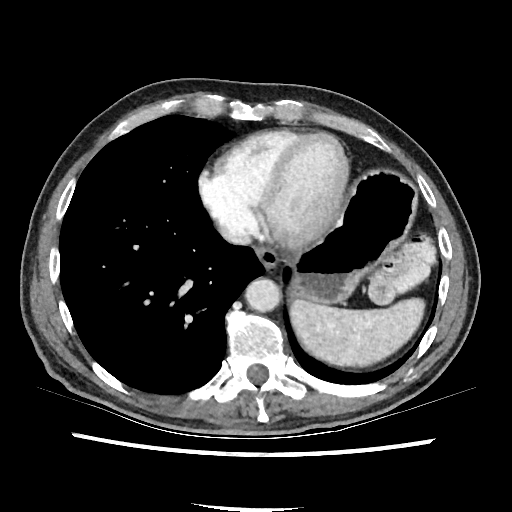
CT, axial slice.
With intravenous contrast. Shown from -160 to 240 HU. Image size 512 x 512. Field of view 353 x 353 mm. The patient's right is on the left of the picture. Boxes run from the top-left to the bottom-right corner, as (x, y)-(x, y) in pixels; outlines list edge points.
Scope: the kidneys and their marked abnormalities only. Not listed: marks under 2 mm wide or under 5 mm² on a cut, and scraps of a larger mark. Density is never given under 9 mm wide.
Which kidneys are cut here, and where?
No kidney is on this slice, which lies roughly 4 cm above the level of the kidneys.
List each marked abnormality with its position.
None.